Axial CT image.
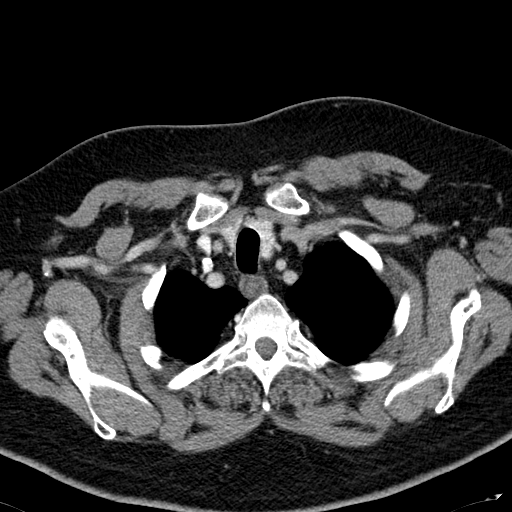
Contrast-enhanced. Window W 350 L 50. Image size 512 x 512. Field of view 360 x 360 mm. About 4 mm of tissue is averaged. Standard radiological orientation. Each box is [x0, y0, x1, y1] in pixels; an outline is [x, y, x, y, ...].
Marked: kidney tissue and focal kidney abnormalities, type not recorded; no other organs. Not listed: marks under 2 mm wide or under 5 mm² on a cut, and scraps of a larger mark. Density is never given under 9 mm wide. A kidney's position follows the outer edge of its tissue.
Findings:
This slice is roughly 24 cm above the level of the kidneys and shows no kidney.